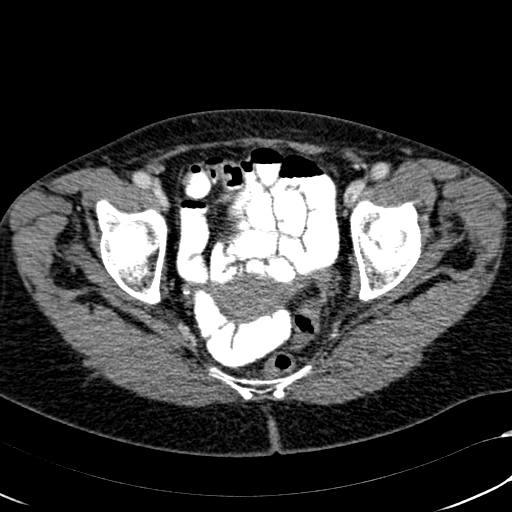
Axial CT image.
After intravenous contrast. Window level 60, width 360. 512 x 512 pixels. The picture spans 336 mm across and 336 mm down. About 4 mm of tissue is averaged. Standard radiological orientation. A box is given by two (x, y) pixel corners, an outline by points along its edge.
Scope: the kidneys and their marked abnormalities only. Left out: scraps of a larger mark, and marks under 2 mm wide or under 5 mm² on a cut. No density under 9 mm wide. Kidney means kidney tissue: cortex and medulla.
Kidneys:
The slice lies below the level of the kidneys, by about 14 cm; no kidney tissue is cut.